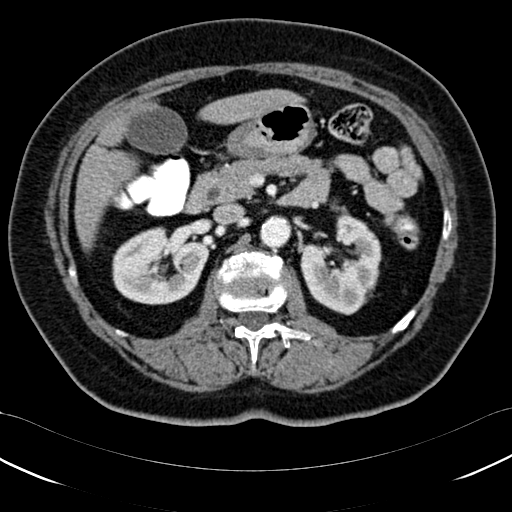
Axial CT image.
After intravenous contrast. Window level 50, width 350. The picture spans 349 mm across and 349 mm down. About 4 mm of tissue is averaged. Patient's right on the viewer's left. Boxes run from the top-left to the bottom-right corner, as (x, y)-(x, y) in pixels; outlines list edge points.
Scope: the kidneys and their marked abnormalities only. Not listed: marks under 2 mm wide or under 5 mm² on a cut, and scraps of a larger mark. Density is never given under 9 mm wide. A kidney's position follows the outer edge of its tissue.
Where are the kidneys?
Right kidney tissue: outline (157, 227) (161, 227) (166, 232) (167, 244) (164, 247) (163, 251) (161, 252) (160, 258) (151, 264) (150, 270) (154, 276) (167, 280) (170, 277) (174, 276) (178, 272) (175, 266) (176, 251) (180, 246) (190, 244) (191, 242) (197, 242) (198, 244) (207, 246) (209, 249) (207, 263) (202, 269) (200, 279) (198, 280) (197, 285) (194, 287) (194, 289) (188, 295) (184, 296) (178, 301) (173, 301) (172, 303) (164, 304) (144, 304) (141, 302) (132, 301) (131, 299) (126, 298) (117, 289) (116, 284) (114, 283) (114, 255) (116, 254) (117, 249) (123, 244) (125, 244) (129, 239) (134, 238) (139, 233) (143, 233) (151, 229) (156, 229). Left kidney tissue: outline (342, 217) (352, 218) (363, 223) (375, 235) (379, 243) (380, 250) (378, 275) (376, 278) (375, 285) (369, 292) (367, 301) (362, 306) (361, 309) (349, 315) (334, 311) (315, 300) (309, 291) (306, 282) (303, 278) (302, 270) (300, 268) (302, 249) (308, 245) (314, 245) (320, 248) (325, 257) (322, 258) (327, 259) (324, 262) (327, 264) (328, 268) (336, 273) (340, 272) (345, 266) (350, 265) (353, 262) (352, 261) (357, 259) (354, 246) (355, 245) (350, 242) (344, 241) (337, 233) (337, 222) (338, 219).
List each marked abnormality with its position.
No focal abnormality is marked in either kidney on this image.